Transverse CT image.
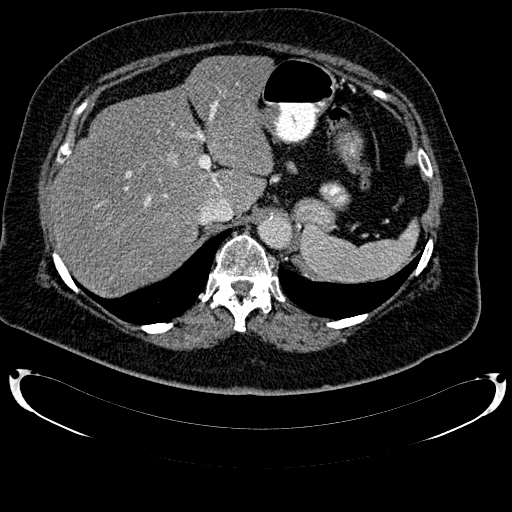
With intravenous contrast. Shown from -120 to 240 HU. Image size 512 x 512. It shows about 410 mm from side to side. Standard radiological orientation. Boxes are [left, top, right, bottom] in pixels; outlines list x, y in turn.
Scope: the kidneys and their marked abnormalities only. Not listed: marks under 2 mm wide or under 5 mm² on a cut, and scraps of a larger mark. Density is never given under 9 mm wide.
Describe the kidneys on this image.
The slice lies above the level of the kidney, by about 5 cm; no kidney tissue is cut.